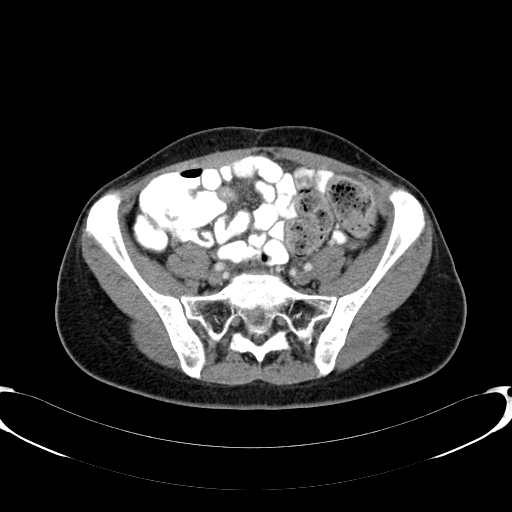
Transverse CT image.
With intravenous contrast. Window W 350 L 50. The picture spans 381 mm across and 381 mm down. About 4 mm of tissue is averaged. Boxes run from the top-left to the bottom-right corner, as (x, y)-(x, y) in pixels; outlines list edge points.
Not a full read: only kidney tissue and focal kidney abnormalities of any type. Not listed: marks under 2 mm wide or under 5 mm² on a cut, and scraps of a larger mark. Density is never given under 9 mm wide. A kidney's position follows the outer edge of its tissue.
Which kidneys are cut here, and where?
This slice is about 6 cm below the level of the kidneys and shows no kidney.
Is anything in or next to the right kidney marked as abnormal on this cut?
No.
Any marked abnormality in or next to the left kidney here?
No.